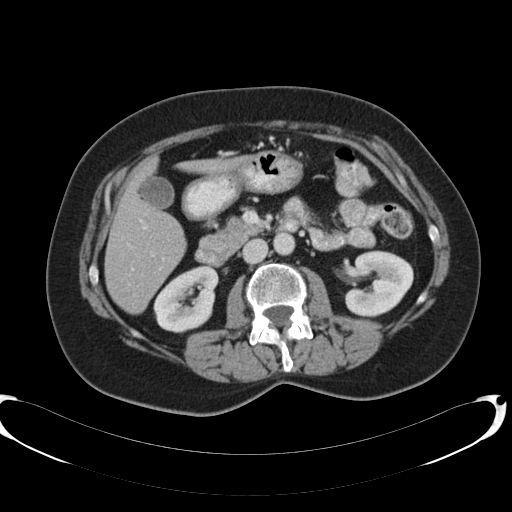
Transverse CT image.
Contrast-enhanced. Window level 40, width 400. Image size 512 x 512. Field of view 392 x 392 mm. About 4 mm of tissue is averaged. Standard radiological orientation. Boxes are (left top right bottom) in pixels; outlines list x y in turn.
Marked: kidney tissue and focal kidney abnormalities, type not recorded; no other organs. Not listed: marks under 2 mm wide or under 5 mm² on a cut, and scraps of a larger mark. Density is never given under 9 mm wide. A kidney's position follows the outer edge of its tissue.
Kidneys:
Right kidney tissue: (152 264 220 334). The left renal parenchyma is at (343 249 415 318), at the level of its middle third.
No focal abnormality is recorded in either kidney on this cut.